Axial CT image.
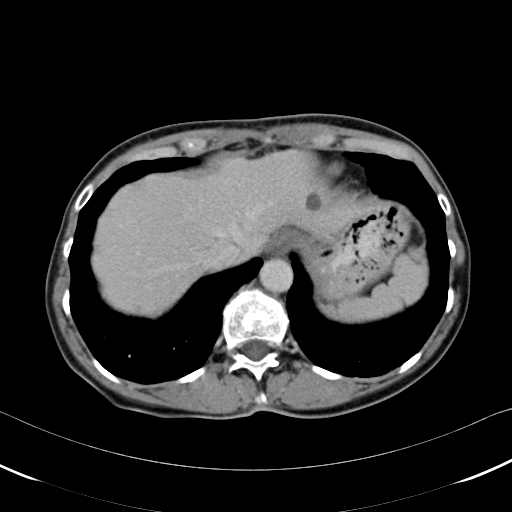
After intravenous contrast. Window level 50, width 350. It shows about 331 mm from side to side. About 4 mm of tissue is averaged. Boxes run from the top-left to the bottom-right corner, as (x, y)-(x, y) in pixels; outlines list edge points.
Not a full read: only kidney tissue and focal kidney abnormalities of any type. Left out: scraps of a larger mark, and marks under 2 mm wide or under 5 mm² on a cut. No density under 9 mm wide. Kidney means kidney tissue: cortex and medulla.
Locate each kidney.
This slice is about 3 cm above the level of the kidneys and shows no kidney.
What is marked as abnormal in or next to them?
None.